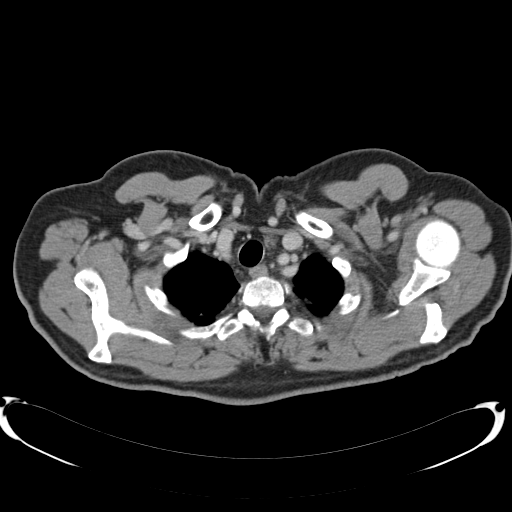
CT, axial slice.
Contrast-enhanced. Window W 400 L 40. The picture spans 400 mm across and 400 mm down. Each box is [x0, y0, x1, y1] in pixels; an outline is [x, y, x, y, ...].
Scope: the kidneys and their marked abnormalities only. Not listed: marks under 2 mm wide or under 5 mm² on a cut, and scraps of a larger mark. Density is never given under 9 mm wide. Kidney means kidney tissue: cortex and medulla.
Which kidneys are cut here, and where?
This slice is roughly 22 cm above the level of the kidneys and shows no kidney.
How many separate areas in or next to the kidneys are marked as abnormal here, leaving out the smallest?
None.